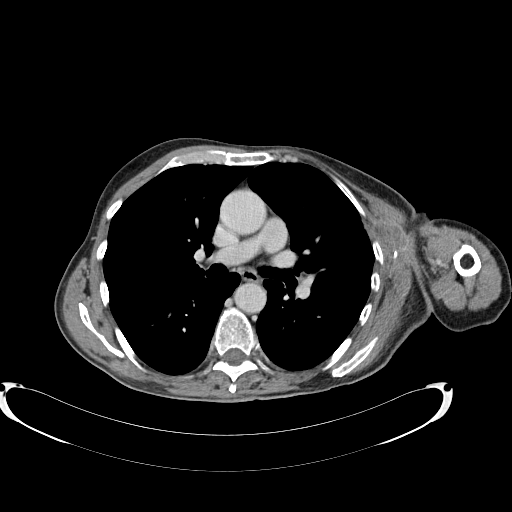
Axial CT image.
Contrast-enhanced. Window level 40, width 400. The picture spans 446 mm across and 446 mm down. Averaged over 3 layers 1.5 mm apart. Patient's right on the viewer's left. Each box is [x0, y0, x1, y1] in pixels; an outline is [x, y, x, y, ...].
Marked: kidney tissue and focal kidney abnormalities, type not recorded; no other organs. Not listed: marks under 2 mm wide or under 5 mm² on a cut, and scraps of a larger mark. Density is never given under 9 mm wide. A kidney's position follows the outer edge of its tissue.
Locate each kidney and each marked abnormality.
No kidney is on this slice, which lies roughly 17 cm above the level of the kidneys.